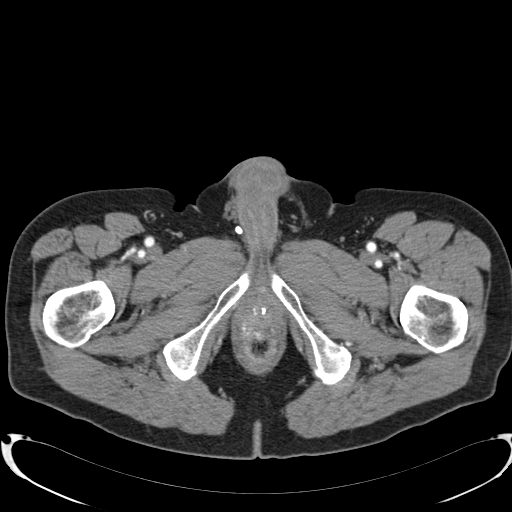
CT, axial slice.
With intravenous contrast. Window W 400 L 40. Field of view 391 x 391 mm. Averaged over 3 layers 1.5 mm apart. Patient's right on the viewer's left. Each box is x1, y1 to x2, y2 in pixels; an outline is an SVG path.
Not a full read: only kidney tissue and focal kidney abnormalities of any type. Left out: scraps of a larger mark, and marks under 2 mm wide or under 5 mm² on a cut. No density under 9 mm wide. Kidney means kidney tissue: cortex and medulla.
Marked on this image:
The slice lies below the level of the kidney, by roughly 21 cm; no kidney tissue is cut.